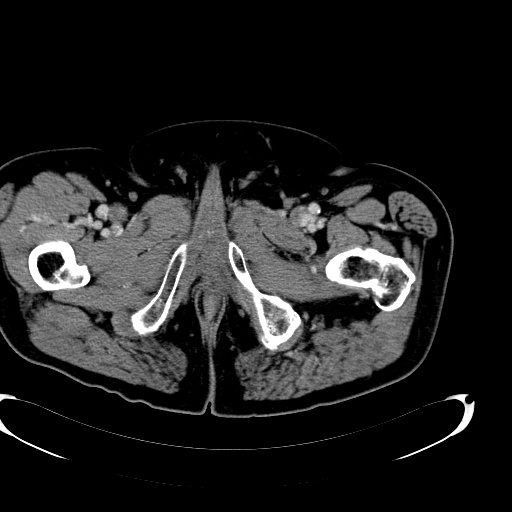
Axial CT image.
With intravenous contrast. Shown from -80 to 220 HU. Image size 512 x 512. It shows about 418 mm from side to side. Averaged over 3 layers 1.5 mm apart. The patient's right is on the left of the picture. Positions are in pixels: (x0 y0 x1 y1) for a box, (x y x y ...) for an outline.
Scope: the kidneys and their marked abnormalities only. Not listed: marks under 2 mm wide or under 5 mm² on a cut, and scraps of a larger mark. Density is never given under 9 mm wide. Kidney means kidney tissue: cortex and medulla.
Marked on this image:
The slice lies below the level of the kidneys, by roughly 20 cm; no kidney tissue is cut.